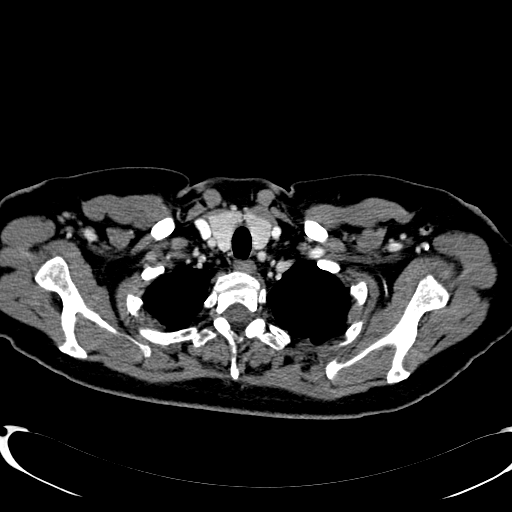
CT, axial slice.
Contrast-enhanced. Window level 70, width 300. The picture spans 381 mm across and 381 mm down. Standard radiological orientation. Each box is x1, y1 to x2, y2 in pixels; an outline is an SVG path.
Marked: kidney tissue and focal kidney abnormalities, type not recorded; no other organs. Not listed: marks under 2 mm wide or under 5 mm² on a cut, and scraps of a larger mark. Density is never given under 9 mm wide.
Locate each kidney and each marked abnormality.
The slice lies above the level of the kidneys, by about 24 cm; no kidney tissue is cut.